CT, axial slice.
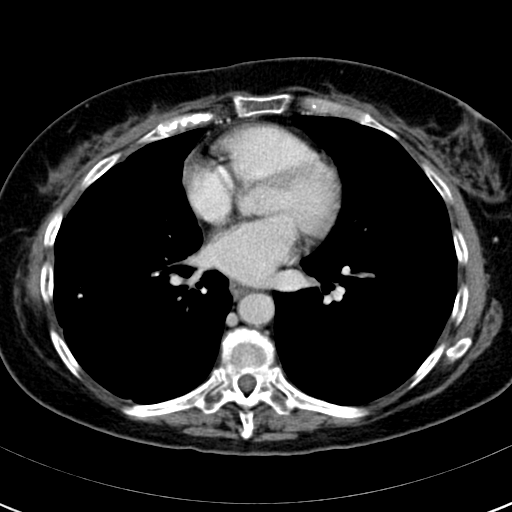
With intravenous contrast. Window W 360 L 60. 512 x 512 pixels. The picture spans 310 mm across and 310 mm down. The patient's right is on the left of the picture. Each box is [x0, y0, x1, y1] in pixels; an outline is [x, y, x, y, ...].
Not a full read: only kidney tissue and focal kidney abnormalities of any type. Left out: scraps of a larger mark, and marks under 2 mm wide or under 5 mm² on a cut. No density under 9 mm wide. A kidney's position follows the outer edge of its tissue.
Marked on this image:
This slice is about 10 cm above the level of the kidneys and shows no kidney.